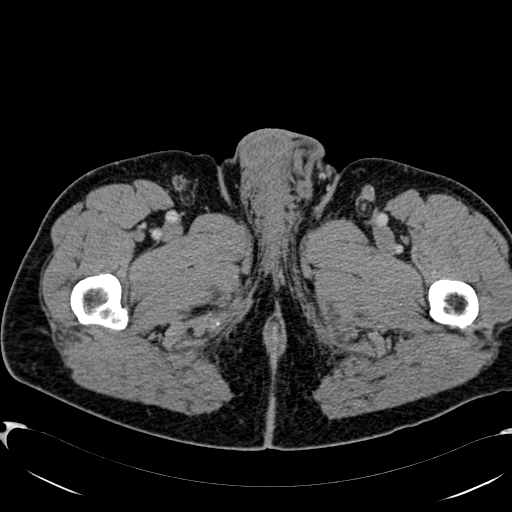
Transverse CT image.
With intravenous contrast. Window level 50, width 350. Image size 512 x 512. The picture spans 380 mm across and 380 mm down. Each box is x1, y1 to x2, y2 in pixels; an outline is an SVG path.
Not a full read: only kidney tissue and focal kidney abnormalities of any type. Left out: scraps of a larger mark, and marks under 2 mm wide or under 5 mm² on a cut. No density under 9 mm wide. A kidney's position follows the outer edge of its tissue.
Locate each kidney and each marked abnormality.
This slice is about 26 cm below the level of the kidney and shows no kidney.